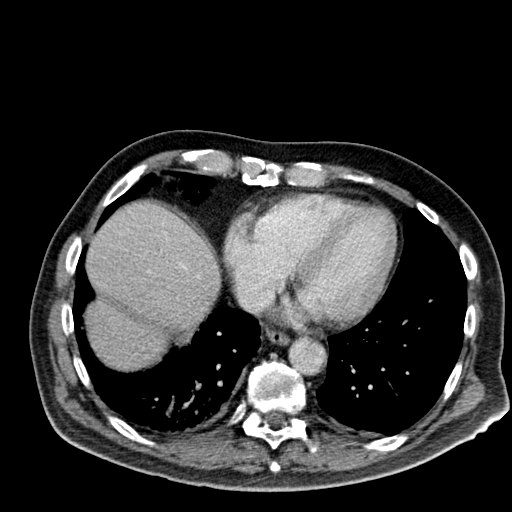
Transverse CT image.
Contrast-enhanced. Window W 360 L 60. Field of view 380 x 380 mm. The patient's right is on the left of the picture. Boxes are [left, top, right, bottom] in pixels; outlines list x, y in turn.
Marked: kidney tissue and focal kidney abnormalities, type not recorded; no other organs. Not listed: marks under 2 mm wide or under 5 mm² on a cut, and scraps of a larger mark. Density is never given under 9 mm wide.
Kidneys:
The slice lies above the level of the kidney, by roughly 8 cm; no kidney tissue is cut.